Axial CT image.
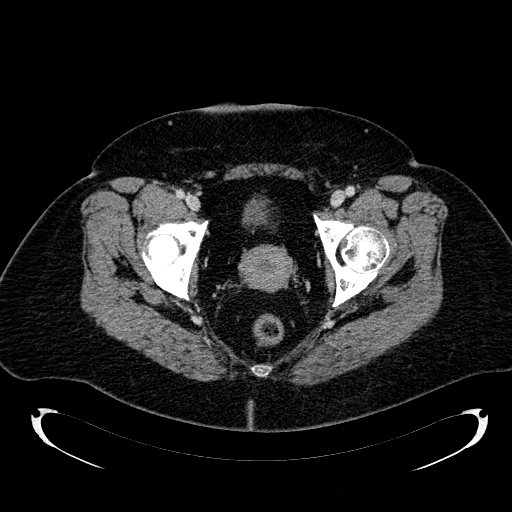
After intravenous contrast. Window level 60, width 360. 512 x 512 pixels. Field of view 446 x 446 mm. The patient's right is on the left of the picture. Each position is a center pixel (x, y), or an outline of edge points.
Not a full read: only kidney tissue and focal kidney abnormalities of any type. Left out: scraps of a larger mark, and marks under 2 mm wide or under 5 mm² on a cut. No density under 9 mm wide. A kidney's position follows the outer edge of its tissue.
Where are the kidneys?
No kidney is on this slice, which lies about 14 cm below the level of the kidneys.
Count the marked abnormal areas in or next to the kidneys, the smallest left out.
None.